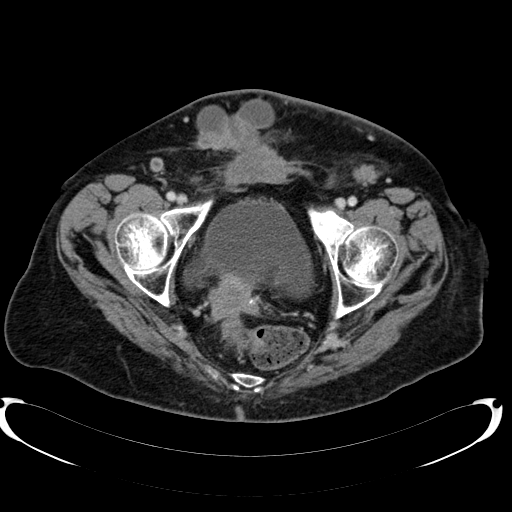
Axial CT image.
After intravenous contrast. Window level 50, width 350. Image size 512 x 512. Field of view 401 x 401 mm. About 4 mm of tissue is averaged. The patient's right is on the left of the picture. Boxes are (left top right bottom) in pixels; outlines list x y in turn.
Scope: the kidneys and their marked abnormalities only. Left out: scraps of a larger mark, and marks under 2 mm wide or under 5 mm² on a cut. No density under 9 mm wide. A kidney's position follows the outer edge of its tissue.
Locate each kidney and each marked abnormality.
No kidney is on this slice, which lies roughly 13 cm below the level of the kidneys.